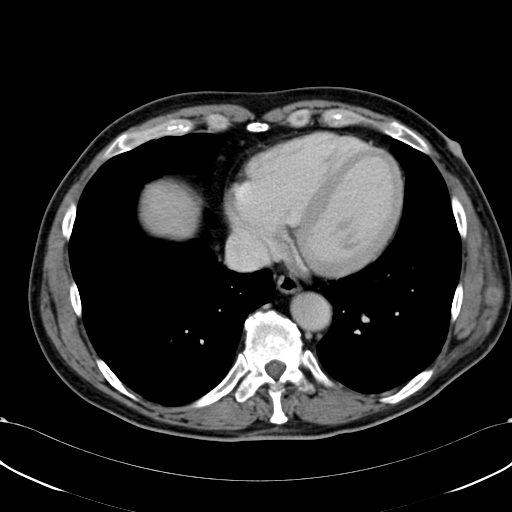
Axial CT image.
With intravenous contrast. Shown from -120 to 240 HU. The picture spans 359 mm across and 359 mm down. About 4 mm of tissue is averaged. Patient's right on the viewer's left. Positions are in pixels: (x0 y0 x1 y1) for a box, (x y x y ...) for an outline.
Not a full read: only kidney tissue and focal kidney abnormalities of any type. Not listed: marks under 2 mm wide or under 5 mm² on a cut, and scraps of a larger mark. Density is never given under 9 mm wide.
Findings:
No kidney is on this slice, which lies about 9 cm above the level of the kidneys.